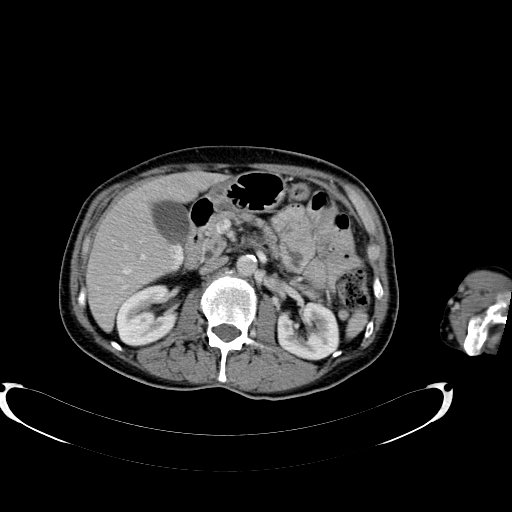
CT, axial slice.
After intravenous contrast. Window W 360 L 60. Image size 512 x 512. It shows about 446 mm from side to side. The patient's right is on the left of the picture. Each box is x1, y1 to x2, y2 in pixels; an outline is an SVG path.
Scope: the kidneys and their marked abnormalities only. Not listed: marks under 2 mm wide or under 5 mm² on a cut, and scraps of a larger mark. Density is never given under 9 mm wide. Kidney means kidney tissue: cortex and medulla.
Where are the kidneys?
Right kidney x1=115 y1=283 x2=179 y2=348, cut through its mid portion. Left kidney tissue: x1=275 y1=301 x2=341 y2=362, at the level of its mid portion.
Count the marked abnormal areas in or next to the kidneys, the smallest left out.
None to list on this cut.
No focal abnormality is marked in the left kidney on this image.